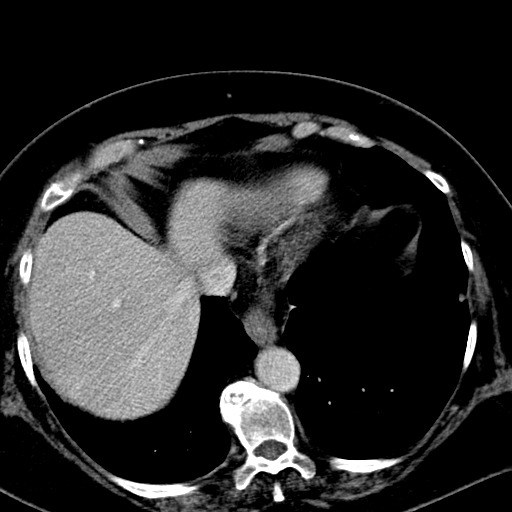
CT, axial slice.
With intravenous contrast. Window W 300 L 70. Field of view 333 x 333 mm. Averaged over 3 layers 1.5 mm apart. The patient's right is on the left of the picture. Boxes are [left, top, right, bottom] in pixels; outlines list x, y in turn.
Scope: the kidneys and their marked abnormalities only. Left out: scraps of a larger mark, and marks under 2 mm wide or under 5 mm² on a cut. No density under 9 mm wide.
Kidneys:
The slice lies above the level of the kidneys, by roughly 6 cm; no kidney tissue is cut.